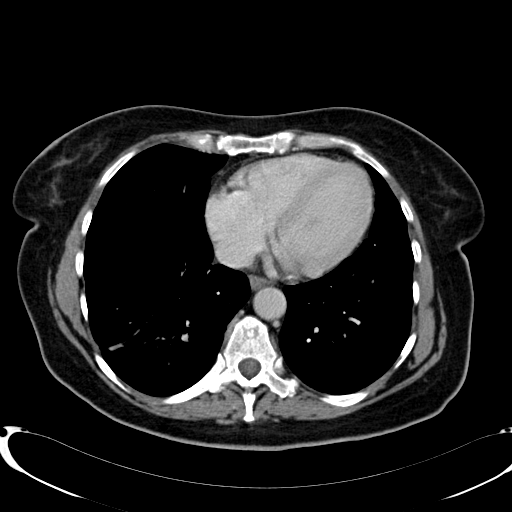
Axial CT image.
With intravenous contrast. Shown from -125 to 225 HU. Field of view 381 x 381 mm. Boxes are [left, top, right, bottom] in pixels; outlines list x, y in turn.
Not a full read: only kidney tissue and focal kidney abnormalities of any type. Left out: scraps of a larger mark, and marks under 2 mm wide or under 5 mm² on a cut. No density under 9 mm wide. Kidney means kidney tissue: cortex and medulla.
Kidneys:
The slice lies above the level of the kidneys, by roughly 7 cm; no kidney tissue is cut.